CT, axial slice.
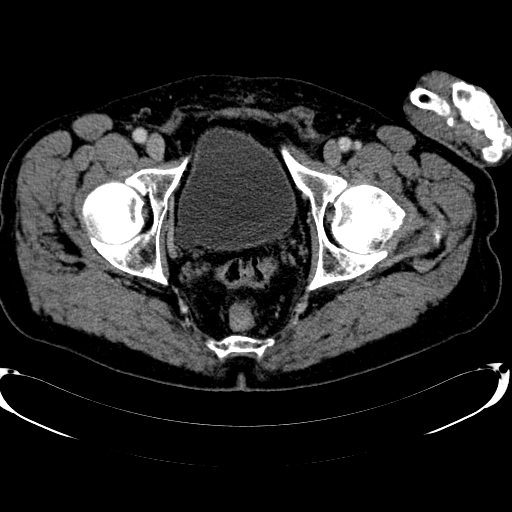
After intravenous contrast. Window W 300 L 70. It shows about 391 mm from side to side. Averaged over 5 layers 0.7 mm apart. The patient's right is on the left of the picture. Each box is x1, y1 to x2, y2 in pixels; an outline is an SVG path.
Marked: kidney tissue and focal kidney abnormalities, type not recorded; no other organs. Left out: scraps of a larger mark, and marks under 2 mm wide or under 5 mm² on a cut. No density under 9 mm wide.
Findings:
The slice lies below the level of the kidneys, by about 16 cm; no kidney tissue is cut.